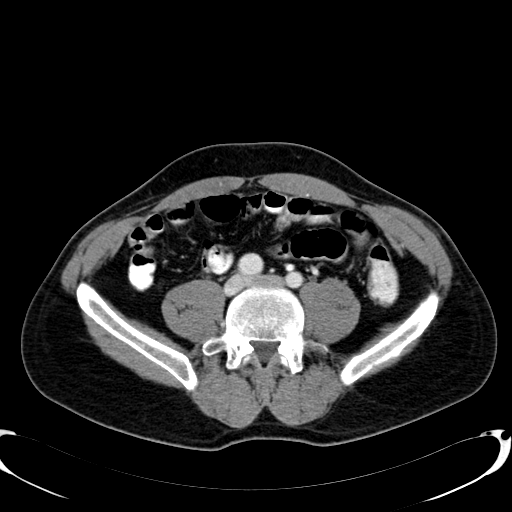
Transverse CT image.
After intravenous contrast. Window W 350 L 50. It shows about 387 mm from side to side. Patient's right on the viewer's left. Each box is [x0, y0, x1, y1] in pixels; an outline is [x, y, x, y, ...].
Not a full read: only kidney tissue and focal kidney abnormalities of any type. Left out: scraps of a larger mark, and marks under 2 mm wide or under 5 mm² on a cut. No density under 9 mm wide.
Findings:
The slice lies below the level of the kidney, by roughly 8 cm; no kidney tissue is cut.